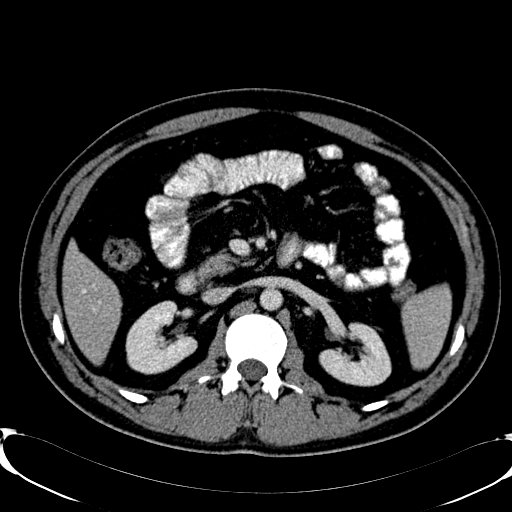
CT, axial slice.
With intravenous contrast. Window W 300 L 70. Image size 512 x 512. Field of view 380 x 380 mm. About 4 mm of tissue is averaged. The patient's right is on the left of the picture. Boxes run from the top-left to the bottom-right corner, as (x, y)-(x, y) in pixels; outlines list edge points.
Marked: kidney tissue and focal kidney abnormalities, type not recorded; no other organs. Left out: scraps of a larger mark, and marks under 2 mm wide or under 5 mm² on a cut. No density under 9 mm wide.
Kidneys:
The right renal parenchyma is at (124, 299)-(198, 375), at the level of its middle third. Left kidney tissue: (318, 320)-(393, 387), at the level of its middle third.
No focal abnormality is recorded in either kidney on this cut.